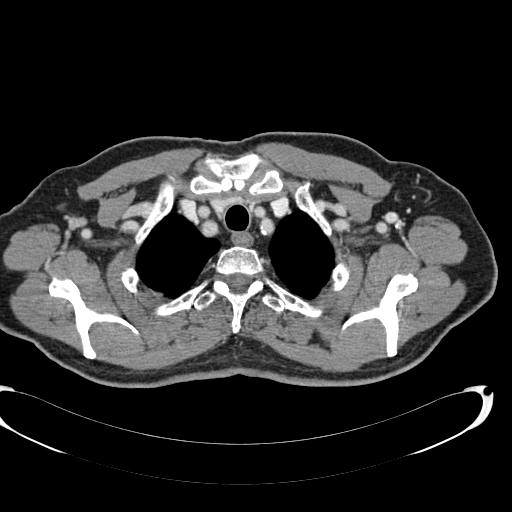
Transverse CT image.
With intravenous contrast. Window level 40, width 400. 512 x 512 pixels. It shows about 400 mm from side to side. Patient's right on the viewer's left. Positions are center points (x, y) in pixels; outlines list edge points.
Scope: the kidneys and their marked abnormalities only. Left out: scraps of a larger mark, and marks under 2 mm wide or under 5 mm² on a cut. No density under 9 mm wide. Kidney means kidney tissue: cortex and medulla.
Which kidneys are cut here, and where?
This slice is roughly 27 cm above the level of the kidney and shows no kidney.
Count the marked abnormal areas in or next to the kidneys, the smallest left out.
None.